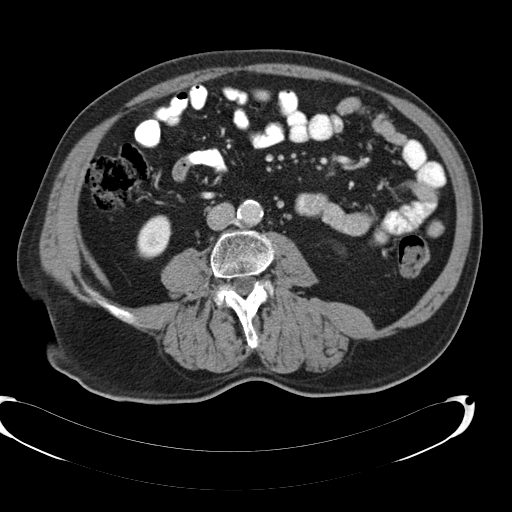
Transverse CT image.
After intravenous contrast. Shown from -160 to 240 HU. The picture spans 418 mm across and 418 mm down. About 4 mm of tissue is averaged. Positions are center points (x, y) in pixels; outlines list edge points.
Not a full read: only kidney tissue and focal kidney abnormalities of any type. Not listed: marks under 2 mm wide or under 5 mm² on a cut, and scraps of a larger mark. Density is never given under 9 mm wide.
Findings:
Right kidney tissue: outline (157, 216) (167, 217) (170, 222) (171, 234) (168, 244) (165, 247) (165, 249) (157, 256) (153, 257) (142, 256) (138, 251) (138, 236) (140, 235) (142, 228) (145, 226) (148, 220); the slice crosses its lower pole. This cut lies at the very end of the left kidney.